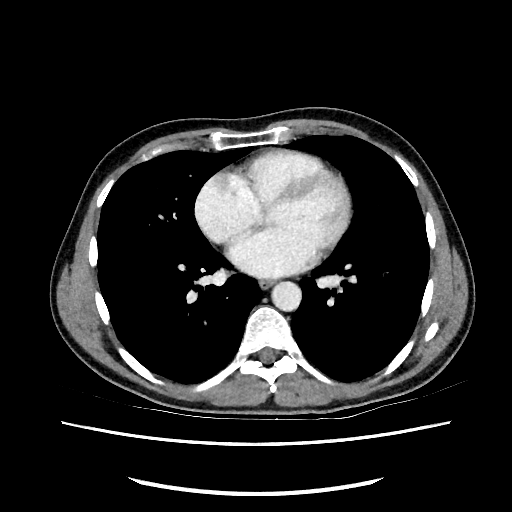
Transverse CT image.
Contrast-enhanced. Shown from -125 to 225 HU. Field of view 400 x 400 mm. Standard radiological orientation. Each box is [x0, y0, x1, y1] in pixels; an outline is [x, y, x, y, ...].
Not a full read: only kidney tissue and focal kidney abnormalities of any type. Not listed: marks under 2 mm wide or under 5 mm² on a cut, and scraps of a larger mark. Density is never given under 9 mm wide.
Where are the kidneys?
No kidney is on this slice, which lies about 12 cm above the level of the kidneys.
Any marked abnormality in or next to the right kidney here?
No.
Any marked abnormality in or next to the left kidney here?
No.